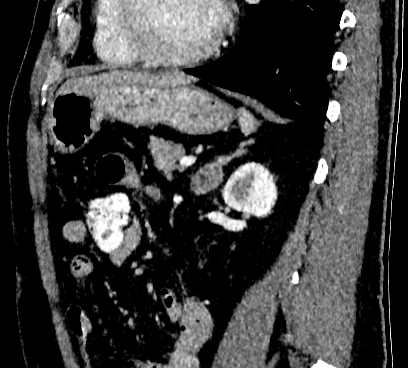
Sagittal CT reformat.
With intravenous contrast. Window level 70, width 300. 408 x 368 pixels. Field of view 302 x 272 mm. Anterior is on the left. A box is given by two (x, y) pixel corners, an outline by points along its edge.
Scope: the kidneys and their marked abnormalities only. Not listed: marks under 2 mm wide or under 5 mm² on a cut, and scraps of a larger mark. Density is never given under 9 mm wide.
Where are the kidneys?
Left kidney tissue: outline (247, 162) (259, 163) (270, 173) (275, 182) (276, 201) (268, 215) (243, 215) (240, 212) (231, 209) (227, 206) (223, 198) (223, 189) (231, 175) (240, 166) (244, 165).
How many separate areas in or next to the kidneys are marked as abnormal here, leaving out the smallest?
None.
No abnormality is recorded in the left kidney on this cut.